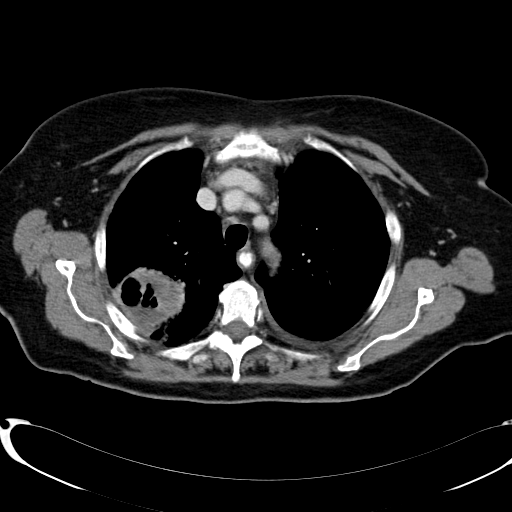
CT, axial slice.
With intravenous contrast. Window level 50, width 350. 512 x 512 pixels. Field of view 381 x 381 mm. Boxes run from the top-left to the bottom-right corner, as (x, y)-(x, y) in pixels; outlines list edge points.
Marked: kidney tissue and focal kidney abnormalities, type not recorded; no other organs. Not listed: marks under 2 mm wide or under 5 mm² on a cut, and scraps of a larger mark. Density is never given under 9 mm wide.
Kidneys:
This slice is about 19 cm above the level of the kidneys and shows no kidney.